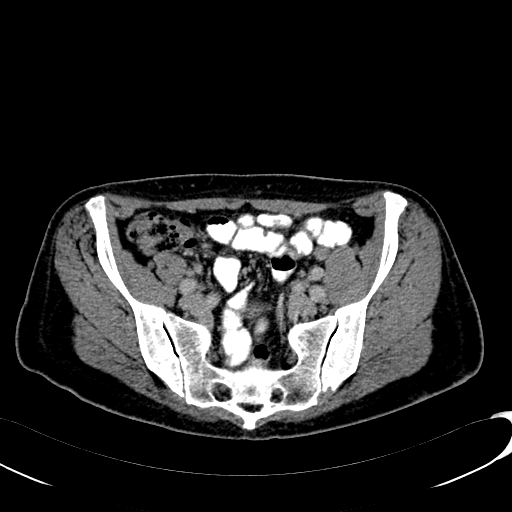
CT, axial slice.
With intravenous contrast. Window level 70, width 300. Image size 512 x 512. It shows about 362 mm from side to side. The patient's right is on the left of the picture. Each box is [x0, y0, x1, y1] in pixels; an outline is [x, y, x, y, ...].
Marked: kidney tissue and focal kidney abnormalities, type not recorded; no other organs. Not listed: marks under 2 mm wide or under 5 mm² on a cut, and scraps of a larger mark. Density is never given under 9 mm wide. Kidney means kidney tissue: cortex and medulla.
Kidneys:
This slice is roughly 10 cm below the level of the kidneys and shows no kidney.